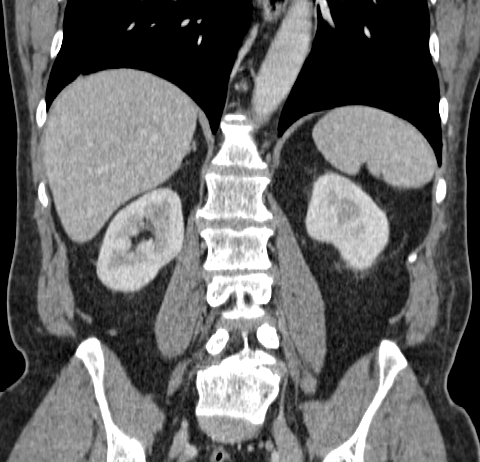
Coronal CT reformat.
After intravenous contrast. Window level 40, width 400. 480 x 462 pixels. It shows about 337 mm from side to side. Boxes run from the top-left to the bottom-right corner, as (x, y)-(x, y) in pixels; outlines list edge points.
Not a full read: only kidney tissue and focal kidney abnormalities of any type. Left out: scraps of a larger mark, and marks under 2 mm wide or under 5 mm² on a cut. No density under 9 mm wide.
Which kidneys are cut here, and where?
Right kidney tissue: (94, 184)-(185, 295). Left kidney tissue: (304, 169)-(392, 274).
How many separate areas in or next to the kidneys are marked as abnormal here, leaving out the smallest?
None.
No lesion is recorded in either kidney on this cut.